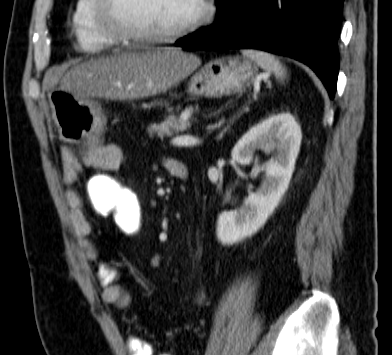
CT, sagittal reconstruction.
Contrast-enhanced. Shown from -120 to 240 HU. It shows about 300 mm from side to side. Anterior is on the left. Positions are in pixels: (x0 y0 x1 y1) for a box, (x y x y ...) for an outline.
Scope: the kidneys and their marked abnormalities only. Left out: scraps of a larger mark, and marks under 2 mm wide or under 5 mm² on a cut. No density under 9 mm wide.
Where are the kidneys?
Left kidney (215 110 303 246).
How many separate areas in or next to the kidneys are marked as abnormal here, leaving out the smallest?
None.
The left kidney shows no marked abnormality here.